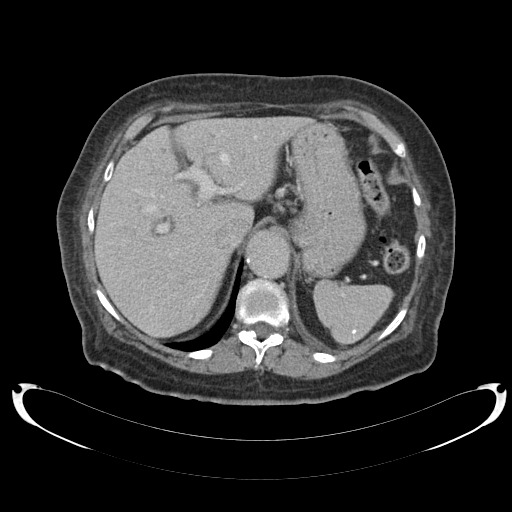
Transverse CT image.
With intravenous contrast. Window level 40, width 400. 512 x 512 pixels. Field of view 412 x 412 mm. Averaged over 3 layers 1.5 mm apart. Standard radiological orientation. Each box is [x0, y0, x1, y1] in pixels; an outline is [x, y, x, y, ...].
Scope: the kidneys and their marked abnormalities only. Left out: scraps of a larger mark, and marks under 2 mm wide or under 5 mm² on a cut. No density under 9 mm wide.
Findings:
The slice lies above the level of the kidneys, by less than 3 cm; no kidney tissue is cut.